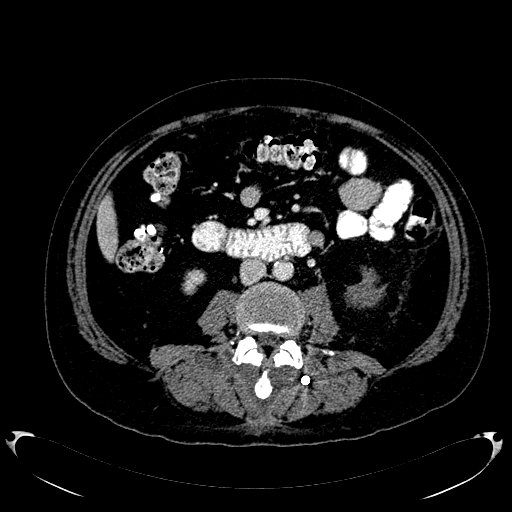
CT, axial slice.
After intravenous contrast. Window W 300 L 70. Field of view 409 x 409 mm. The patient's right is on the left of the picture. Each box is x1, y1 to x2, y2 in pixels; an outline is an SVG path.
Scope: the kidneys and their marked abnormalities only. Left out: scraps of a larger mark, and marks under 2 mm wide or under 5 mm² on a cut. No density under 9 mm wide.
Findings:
Right kidney tissue: x1=181 y1=266 x2=210 y2=297; the slice crosses its lower pole. On the left, this cut meets only the abnormality; it joins the kidney tissue on other slices.
31 x 28 mm abnormality of the left kidney, outline M362 267H365L368 271L370 272L371 269L375 271L378 276L377 285L382 288L381 298L376 304L371 306L357 305L353 303L348 297L347 289L350 286L357 285L363 281Z; attenuation near 35 HU.
The right kidney shows no marked abnormality here.